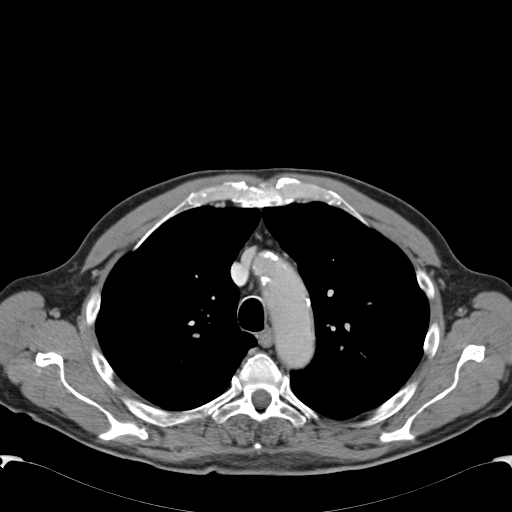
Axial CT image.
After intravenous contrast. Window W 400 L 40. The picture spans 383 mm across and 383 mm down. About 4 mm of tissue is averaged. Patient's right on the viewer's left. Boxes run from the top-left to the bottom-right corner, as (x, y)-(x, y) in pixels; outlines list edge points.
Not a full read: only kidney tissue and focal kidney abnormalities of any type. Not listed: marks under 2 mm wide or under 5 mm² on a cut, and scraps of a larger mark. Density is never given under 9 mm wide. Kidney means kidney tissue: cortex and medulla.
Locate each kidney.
This slice is about 18 cm above the level of the kidneys and shows no kidney.
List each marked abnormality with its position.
None.